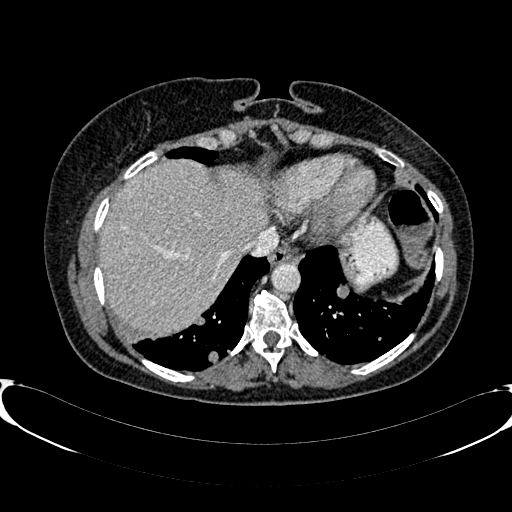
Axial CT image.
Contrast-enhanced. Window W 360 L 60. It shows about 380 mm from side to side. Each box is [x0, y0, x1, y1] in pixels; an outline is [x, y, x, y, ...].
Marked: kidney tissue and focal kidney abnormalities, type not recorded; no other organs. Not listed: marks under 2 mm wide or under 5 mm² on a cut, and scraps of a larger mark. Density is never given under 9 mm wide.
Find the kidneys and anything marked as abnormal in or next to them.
No kidney is on this slice, which lies about 4 cm above the level of the kidneys.